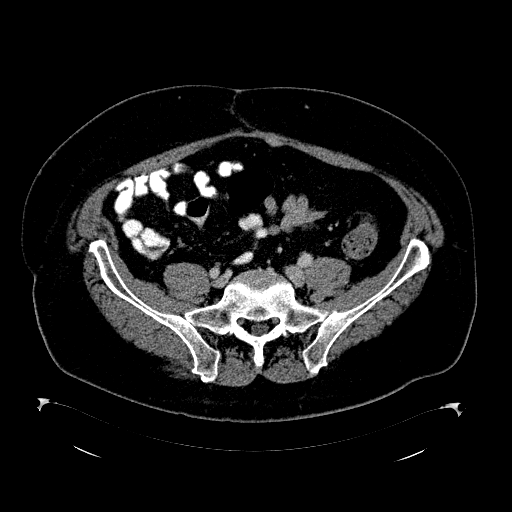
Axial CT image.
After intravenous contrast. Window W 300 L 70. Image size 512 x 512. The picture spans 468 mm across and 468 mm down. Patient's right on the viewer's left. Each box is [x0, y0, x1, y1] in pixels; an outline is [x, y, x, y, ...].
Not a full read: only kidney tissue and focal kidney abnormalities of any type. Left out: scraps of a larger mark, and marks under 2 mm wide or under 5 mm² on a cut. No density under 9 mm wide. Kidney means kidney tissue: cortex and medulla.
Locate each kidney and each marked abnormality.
This slice is roughly 9 cm below the level of the kidneys and shows no kidney.